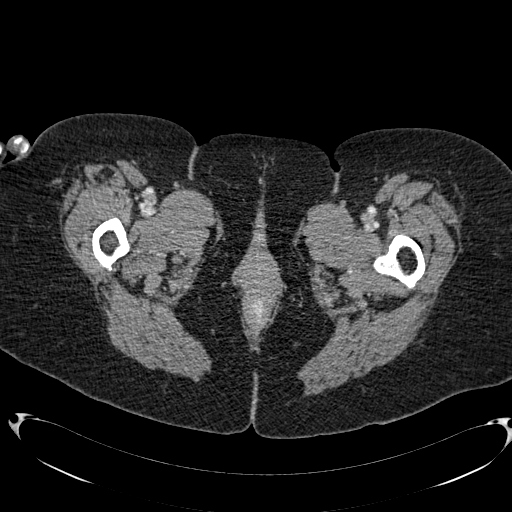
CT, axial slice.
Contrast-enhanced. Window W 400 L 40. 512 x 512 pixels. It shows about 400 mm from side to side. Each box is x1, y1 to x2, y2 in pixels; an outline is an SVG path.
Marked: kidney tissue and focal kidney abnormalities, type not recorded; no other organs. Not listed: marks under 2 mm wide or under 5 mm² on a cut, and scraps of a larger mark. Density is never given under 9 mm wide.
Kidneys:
This slice is roughly 20 cm below the level of the kidneys and shows no kidney.